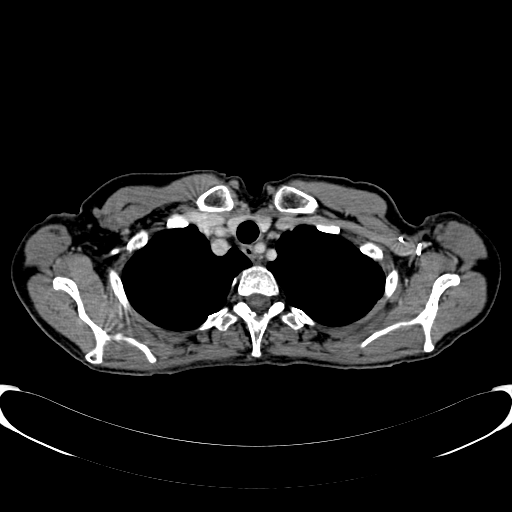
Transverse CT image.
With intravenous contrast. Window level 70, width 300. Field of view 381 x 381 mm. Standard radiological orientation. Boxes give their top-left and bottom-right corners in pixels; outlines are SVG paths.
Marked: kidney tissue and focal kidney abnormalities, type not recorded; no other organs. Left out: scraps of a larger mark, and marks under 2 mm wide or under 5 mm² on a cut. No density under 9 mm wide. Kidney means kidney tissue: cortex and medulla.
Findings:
The slice lies above the level of the kidneys, by roughly 22 cm; no kidney tissue is cut.